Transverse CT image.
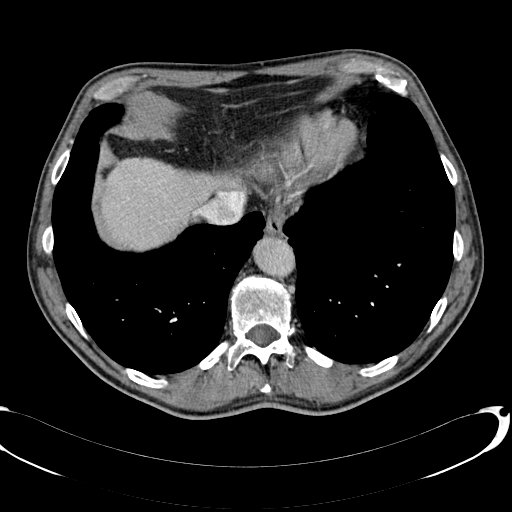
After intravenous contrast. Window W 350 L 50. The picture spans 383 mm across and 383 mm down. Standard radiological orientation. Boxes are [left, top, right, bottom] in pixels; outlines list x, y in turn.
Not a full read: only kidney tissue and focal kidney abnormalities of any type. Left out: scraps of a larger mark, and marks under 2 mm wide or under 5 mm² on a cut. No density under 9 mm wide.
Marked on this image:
This slice is about 5 cm above the level of the kidneys and shows no kidney.